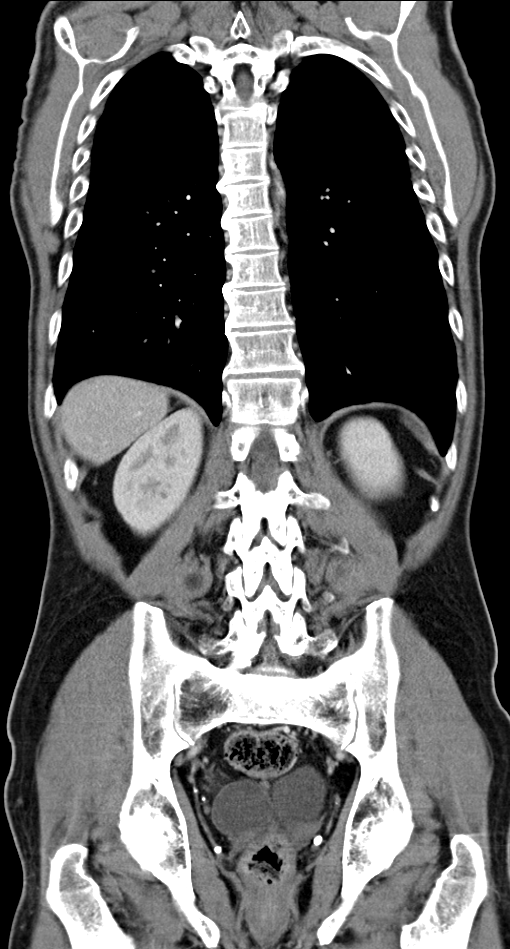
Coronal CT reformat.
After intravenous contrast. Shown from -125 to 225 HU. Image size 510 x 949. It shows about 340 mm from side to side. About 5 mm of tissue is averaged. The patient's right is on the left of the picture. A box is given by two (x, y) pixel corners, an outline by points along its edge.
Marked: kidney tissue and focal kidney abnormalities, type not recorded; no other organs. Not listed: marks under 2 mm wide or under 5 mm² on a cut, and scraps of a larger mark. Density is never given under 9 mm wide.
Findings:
Right kidney tissue: outline (180, 410) (194, 412) (199, 416) (200, 419) (202, 445) (201, 456) (196, 473) (185, 497) (169, 518) (153, 532) (140, 533) (127, 523) (115, 505) (113, 496) (115, 475) (121, 460) (130, 450) (130, 448) (146, 432) (151, 430) (176, 411). Left kidney tissue: outline (362, 418) (378, 421) (390, 436) (393, 445) (401, 460) (403, 469) (400, 485) (396, 490) (382, 490) (376, 495) (372, 495) (367, 491) (359, 488) (352, 476) (351, 471) (348, 468) (341, 451) (342, 428) (349, 421).
No focal abnormality is recorded in either kidney on this cut.